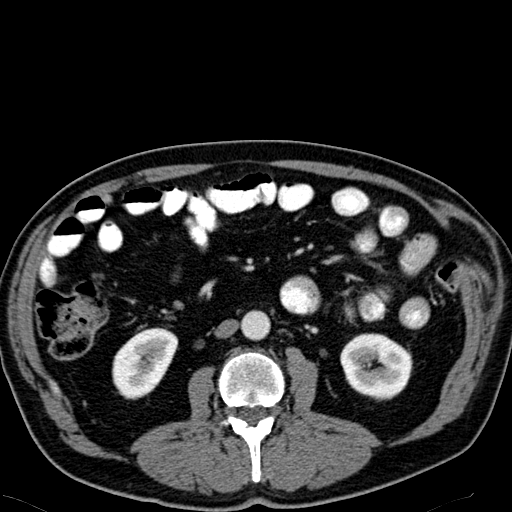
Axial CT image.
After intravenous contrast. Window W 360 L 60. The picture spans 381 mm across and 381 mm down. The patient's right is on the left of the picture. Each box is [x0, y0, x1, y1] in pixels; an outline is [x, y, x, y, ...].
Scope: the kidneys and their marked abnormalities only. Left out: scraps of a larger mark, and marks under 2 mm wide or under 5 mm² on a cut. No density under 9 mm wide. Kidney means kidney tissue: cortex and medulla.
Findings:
The right renal parenchyma is at [111, 326, 181, 401]; the slice crosses its lower pole. Left kidney tissue: [339, 333, 415, 401], at the level of its lower pole.
No focal abnormality is marked in either kidney on this image.